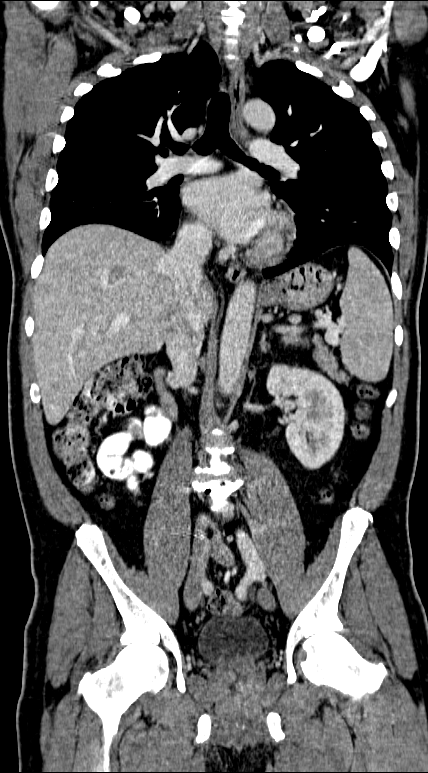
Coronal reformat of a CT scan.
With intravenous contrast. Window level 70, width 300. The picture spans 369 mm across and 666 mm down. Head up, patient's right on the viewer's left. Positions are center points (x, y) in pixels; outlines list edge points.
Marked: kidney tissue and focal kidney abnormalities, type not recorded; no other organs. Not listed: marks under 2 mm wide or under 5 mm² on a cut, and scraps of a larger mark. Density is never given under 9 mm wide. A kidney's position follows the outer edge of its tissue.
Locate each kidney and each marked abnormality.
The right kidney is not seen on this cut. Left kidney tissue: outline (275, 366) (285, 366) (292, 371) (311, 371) (313, 373) (320, 374) (332, 383) (341, 395) (342, 403) (344, 404) (345, 409) (344, 433) (342, 435) (340, 446) (336, 454) (325, 465) (323, 465) (320, 468) (315, 470) (305, 468) (297, 460) (289, 447) (286, 437) (286, 430) (288, 425) (294, 418) (298, 406) (298, 400) (295, 395) (276, 397) (268, 392) (268, 373).
The left kidney shows no marked abnormality here.